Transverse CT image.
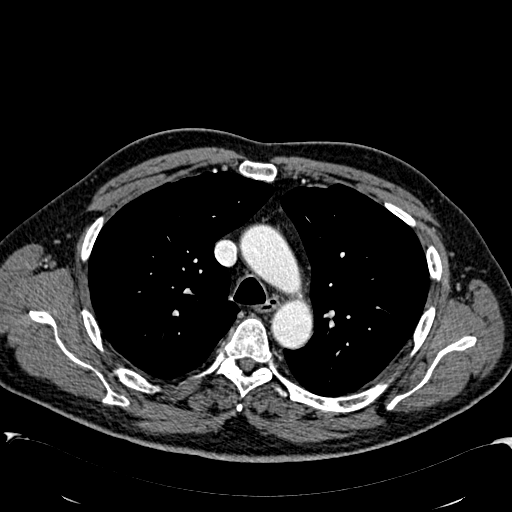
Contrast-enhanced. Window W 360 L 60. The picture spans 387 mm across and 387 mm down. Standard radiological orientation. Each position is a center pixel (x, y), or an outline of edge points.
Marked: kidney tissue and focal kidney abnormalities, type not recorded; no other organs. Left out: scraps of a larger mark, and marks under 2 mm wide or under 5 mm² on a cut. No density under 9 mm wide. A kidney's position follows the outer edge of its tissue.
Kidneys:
No kidney is on this slice, which lies roughly 18 cm above the level of the kidneys.